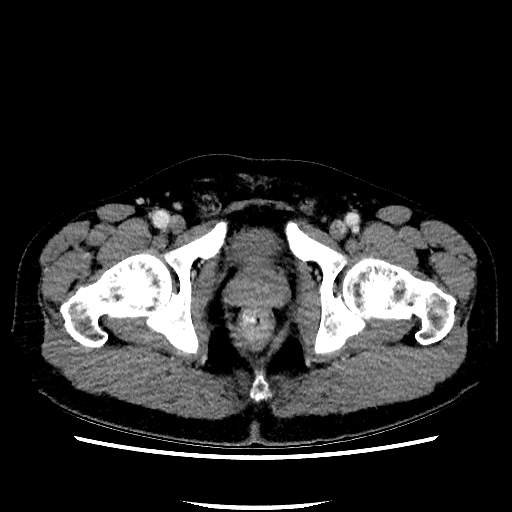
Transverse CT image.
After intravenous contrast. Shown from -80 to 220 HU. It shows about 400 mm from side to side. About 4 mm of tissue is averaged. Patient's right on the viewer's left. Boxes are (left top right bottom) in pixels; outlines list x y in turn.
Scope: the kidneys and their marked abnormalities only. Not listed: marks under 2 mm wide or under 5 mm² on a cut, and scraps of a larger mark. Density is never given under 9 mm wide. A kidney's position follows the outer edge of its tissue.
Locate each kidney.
This slice is roughly 21 cm below the level of the kidneys and shows no kidney.
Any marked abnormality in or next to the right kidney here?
No.
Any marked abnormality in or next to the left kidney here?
No.